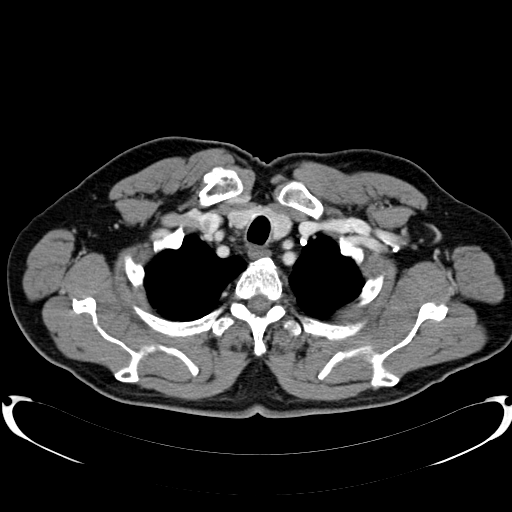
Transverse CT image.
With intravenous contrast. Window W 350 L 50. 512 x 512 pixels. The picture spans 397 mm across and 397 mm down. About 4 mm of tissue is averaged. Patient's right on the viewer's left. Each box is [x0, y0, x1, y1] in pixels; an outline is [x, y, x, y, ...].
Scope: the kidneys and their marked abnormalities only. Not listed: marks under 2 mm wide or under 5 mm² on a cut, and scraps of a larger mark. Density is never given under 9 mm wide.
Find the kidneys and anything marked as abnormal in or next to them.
This slice is about 25 cm above the level of the kidneys and shows no kidney.